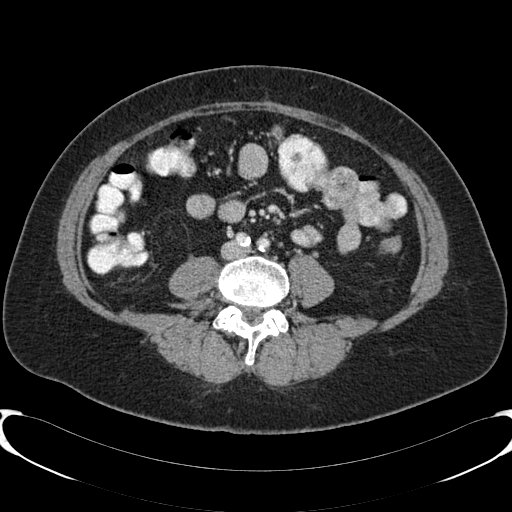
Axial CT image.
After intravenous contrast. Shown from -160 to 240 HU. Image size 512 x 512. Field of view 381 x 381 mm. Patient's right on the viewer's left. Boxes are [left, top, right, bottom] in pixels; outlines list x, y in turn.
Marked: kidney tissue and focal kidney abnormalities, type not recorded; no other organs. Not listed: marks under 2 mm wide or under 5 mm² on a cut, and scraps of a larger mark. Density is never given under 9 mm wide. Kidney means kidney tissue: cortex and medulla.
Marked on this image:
No kidney is on this slice, which lies less than 3 cm below the level of the kidneys.